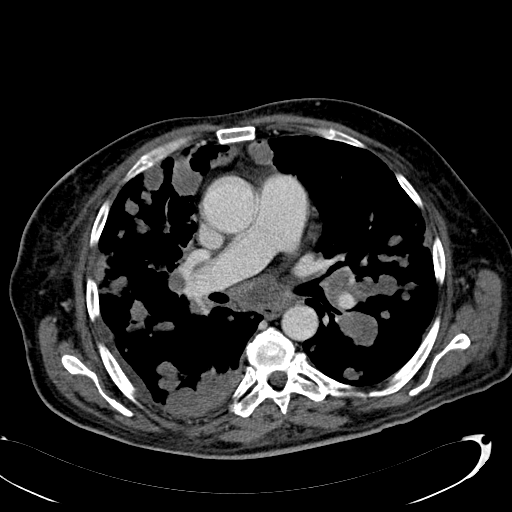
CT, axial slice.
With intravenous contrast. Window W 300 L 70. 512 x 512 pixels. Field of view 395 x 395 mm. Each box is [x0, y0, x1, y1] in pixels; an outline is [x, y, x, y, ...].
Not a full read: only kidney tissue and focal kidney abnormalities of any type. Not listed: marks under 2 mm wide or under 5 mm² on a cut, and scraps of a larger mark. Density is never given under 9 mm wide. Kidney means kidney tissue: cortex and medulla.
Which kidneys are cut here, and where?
The slice lies above the level of the kidneys, by roughly 13 cm; no kidney tissue is cut.
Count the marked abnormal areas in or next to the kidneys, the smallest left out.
None.